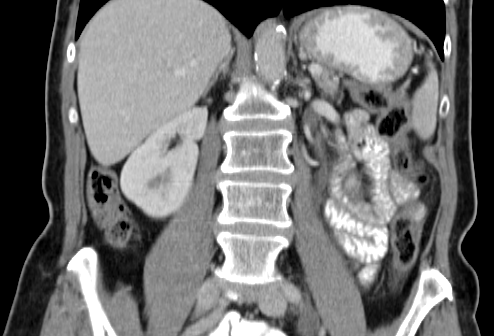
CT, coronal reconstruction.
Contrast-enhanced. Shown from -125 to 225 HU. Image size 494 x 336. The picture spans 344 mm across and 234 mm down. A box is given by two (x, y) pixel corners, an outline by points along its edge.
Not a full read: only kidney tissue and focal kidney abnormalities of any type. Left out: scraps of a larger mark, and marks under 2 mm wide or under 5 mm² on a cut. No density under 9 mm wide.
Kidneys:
The right renal parenchyma is at (118, 104)-(210, 220). Left kidney tissue: (345, 175)-(363, 193).
No abnormality is recorded in either kidney on this cut.